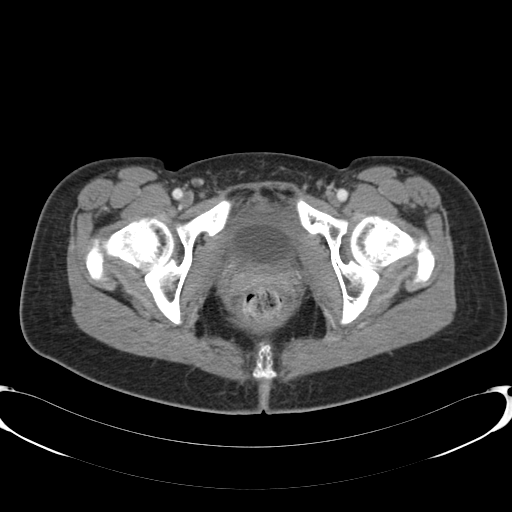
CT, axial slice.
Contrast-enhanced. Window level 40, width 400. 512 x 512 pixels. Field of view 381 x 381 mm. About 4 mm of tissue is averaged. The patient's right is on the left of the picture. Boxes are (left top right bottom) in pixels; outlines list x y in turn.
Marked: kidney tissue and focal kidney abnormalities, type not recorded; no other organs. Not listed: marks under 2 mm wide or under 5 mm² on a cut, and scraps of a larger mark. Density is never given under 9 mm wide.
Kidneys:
This slice is roughly 16 cm below the level of the kidneys and shows no kidney.